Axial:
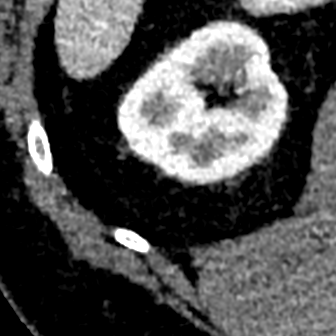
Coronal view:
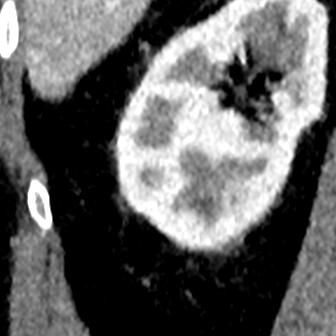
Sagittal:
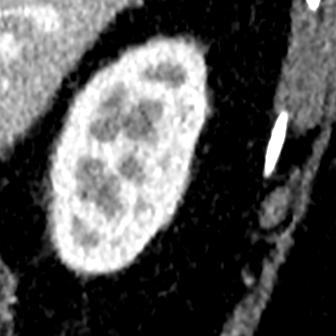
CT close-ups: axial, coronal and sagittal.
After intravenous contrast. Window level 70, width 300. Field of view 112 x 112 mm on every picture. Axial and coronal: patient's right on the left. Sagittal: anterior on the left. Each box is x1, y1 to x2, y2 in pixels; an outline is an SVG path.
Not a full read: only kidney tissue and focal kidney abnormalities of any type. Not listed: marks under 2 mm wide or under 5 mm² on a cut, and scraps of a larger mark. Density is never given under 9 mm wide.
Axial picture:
Right kidney x1=116 y1=19 x2=290 y2=188.
No lesion is recorded in the right kidney on this cut.
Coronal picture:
The right renal parenchyma is at x1=115 y1=0 x2=330 y2=253.
The right kidney shows no marked lesion here.
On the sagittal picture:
Right kidney x1=49 y1=36 x2=208 y2=276.
The right kidney shows no marked lesion here.